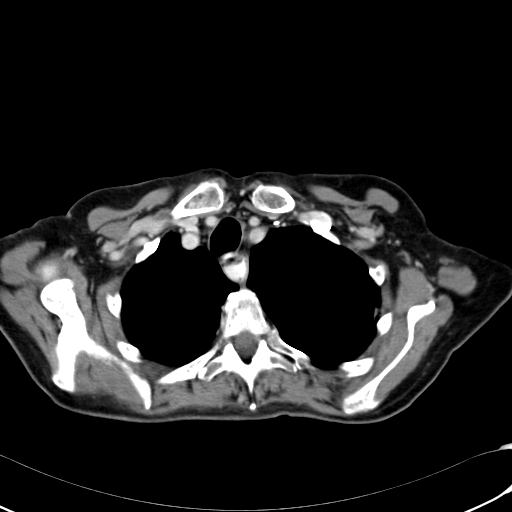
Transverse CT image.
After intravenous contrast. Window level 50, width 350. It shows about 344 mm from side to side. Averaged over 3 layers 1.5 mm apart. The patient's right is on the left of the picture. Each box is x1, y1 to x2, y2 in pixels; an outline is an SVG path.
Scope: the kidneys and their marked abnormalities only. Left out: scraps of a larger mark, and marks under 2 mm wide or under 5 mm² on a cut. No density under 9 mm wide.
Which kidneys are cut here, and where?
The slice lies above the level of the kidneys, by roughly 20 cm; no kidney tissue is cut.
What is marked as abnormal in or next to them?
None.